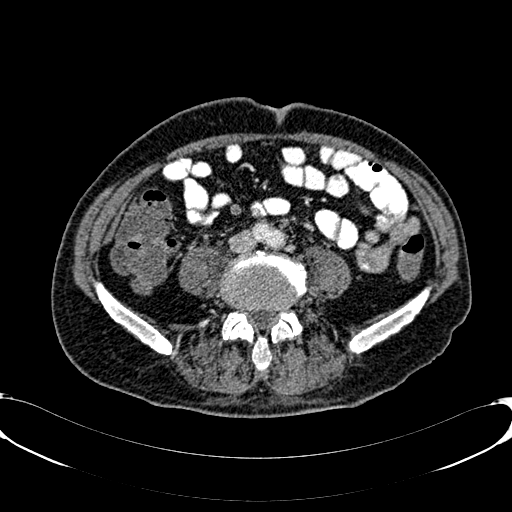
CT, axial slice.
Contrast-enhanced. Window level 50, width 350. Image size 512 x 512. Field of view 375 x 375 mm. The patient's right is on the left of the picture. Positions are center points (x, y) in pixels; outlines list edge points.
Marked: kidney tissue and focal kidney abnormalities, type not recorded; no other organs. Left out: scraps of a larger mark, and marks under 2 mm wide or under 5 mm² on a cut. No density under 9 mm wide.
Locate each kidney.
This slice is roughly 3 cm below the level of the kidneys and shows no kidney.
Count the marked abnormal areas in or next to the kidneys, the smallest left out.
None.